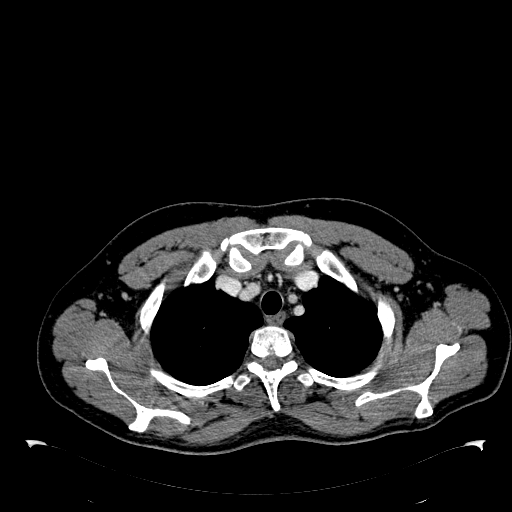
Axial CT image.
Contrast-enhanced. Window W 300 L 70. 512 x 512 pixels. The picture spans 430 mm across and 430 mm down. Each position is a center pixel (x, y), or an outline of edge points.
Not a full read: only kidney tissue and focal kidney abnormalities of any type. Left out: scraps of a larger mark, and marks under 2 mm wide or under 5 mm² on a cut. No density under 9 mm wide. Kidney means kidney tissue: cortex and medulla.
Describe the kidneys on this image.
No kidney is on this slice, which lies roughly 24 cm above the level of the kidneys.